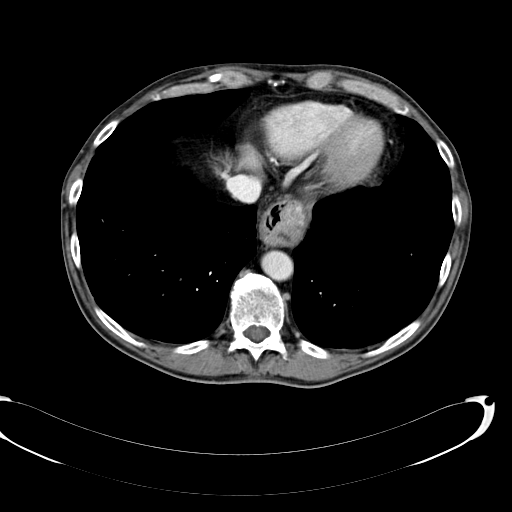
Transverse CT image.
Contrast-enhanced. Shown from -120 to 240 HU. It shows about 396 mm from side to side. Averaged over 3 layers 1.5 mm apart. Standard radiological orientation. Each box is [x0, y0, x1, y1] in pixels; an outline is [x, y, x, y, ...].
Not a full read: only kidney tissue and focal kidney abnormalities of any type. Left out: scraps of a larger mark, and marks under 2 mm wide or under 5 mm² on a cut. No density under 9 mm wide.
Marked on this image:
This slice is about 4 cm above the level of the kidney and shows no kidney.